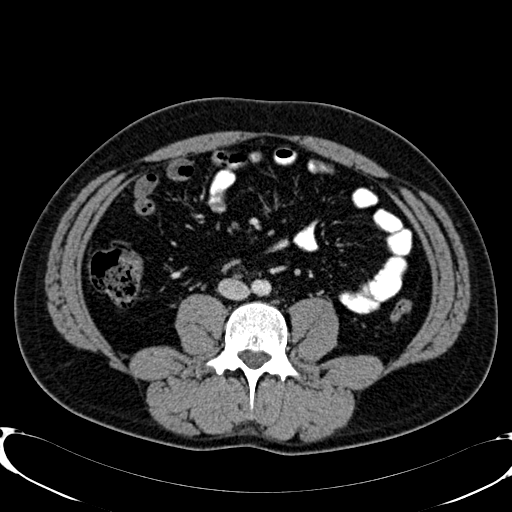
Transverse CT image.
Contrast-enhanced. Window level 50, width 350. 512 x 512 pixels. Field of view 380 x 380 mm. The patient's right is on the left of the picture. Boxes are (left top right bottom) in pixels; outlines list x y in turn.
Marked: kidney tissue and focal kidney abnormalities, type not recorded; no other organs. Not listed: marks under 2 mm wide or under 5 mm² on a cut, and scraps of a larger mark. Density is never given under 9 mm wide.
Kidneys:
This slice is roughly 3 cm below the level of the kidneys and shows no kidney.